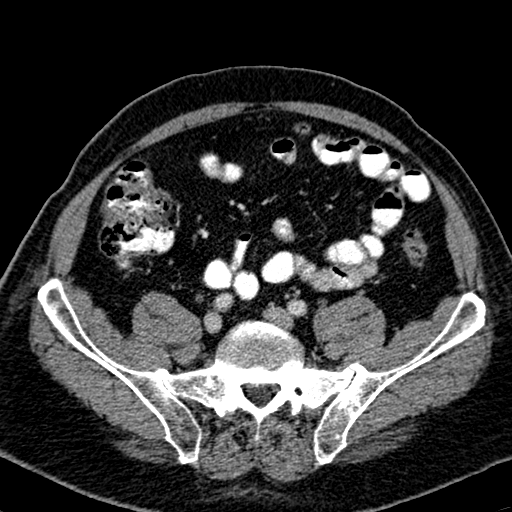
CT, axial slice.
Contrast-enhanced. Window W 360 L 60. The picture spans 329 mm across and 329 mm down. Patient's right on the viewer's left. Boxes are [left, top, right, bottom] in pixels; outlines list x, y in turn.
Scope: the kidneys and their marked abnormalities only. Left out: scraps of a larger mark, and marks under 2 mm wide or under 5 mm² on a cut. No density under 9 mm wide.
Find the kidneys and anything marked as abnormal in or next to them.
No kidney is on this slice, which lies about 5 cm below the level of the kidneys.